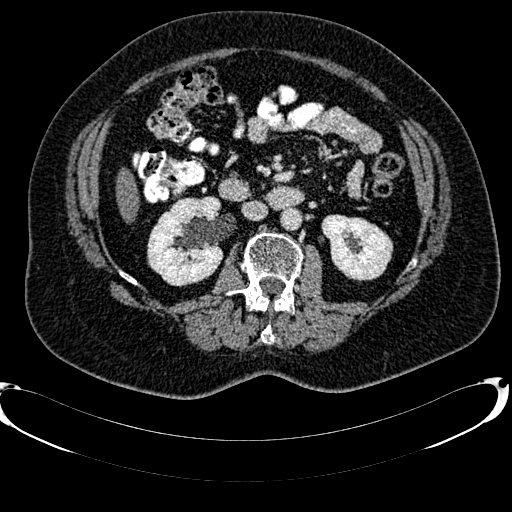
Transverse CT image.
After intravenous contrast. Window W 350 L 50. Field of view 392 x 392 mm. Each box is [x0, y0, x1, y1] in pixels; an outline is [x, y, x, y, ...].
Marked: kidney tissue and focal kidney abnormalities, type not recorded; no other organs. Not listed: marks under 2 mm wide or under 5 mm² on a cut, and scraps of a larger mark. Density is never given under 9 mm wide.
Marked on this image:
Right kidney tissue: [146, 194, 224, 287], cut through its mid portion. The left renal parenchyma is at [320, 213, 393, 281]; the slice crosses its lower pole.
No focal abnormality is recorded in either kidney on this cut.